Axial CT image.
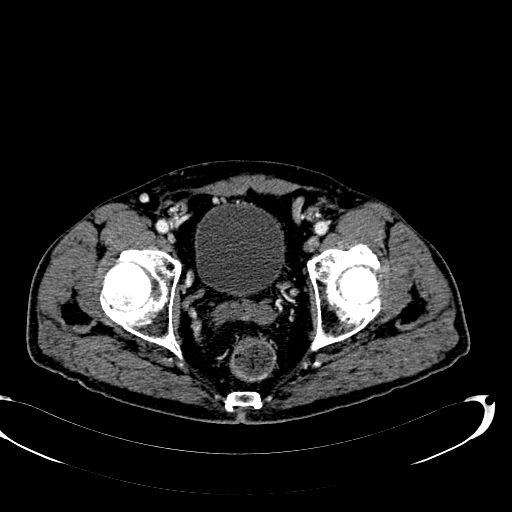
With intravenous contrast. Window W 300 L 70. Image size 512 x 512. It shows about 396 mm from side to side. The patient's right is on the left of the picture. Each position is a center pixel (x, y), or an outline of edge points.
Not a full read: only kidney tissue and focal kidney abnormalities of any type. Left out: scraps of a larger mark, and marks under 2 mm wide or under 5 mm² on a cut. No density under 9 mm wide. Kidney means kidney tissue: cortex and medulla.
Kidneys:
The slice lies below the level of the kidney, by roughly 15 cm; no kidney tissue is cut.